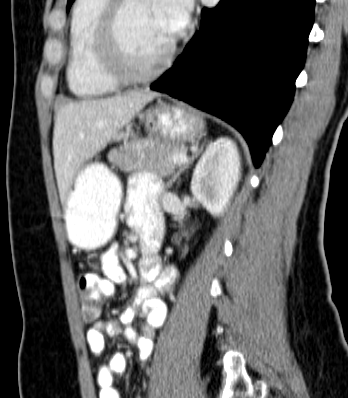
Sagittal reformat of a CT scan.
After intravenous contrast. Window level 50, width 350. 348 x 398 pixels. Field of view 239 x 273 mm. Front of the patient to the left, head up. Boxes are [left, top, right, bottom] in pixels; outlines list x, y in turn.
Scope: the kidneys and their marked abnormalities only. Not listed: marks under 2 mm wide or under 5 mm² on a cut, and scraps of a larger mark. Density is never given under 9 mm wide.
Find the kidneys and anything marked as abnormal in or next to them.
Left kidney tissue: outline [222, 137, 232, 138, 238, 146, 241, 173, 236, 191, 232, 196, 226, 210, 220, 215, 212, 216, 196, 200, 191, 192, 192, 174, 195, 166, 207, 147, 215, 140].
No abnormality is recorded in the left kidney on this cut.